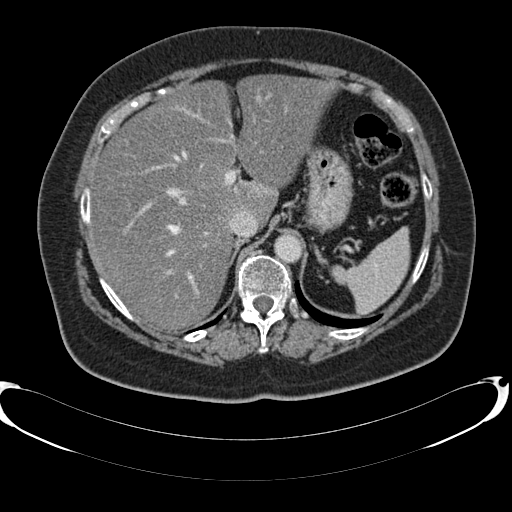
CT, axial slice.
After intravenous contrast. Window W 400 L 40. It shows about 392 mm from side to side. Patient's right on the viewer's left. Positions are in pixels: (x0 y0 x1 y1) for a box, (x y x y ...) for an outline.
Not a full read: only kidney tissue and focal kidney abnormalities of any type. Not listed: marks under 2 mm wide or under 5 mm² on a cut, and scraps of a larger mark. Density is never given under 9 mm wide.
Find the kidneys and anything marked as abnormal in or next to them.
The slice lies above the level of the kidneys, by less than 3 cm; no kidney tissue is cut.